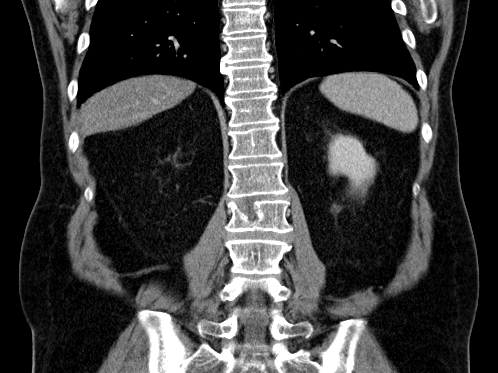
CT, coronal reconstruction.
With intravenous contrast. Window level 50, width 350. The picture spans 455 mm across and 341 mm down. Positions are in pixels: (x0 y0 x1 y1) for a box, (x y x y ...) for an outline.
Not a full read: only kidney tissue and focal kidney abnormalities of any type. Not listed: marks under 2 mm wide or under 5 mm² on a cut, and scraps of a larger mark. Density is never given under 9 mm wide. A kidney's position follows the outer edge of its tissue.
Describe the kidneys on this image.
The right kidney is not seen on this cut. Left kidney (327 132 378 194).
The left kidney shows no marked focal lesion here.